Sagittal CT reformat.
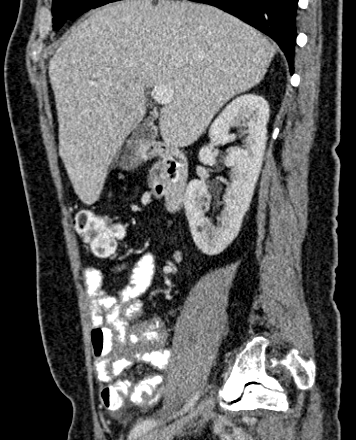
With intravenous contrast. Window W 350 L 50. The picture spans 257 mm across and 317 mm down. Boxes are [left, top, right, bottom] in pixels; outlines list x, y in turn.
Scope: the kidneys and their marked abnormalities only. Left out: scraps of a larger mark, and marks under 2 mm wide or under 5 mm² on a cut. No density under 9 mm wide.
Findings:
Right kidney tissue: in two parts, outline [244, 94, 254, 94, 264, 97, 269, 104, 269, 119, 267, 123, 267, 142, 265, 148, 265, 156, 263, 159, 260, 175, 258, 177, 253, 194, 253, 198, 244, 217, 238, 236, 225, 250, 215, 255, 207, 255, 198, 248, 193, 240, 186, 216, 184, 197, 190, 181, 193, 179, 202, 180, 209, 192, 209, 213, 207, 217, 216, 226, 219, 224, 217, 216, 221, 212, 223, 207, 224, 194, 227, 188, 233, 182, 233, 181, 230, 178, 230, 173, 233, 170, 233, 169, 225, 165, 224, 163, 224, 159, 227, 154, 227, 149, 244, 149, 246, 147, 244, 140, 248, 136, 248, 130, 246, 127, 242, 125, 233, 127, 230, 130, 230, 131, 237, 137, 228, 143, 223, 143, 219, 145, 212, 144, 208, 138, 208, 134, 210, 132, 210, 127, 213, 121, 223, 109, 236, 97] and outline [205, 146, 211, 152, 217, 154, 216, 162, 214, 165, 204, 165, 200, 162, 199, 153, 201, 148].
- Right renal lesion, at [196, 225, 203, 233]; smaller than 5 mm in this plane.